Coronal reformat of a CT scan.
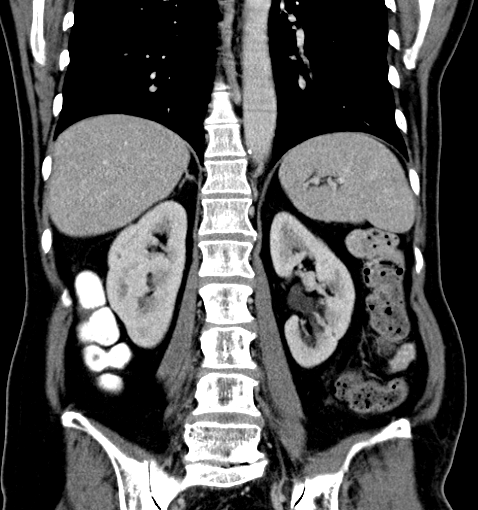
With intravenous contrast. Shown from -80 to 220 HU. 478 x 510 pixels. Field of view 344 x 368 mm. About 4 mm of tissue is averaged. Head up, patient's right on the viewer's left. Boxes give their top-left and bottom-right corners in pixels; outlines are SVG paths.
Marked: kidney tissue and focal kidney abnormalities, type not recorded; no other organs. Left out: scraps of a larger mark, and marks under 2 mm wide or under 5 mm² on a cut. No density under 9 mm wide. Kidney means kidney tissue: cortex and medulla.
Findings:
Right kidney x1=104 y1=199 x2=189 y2=350. Left kidney tissue: x1=268 y1=210 x2=357 y2=369.
- Abnormality of the right kidney, at x1=116 y1=254 x2=122 y2=259; only its edge is cut here.